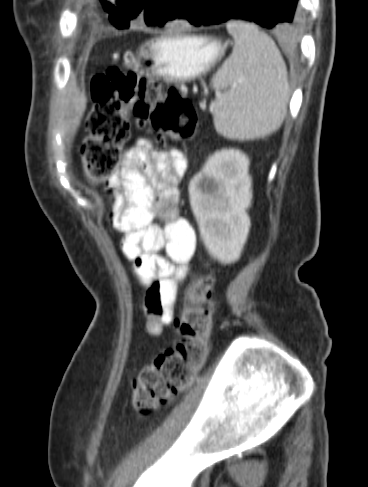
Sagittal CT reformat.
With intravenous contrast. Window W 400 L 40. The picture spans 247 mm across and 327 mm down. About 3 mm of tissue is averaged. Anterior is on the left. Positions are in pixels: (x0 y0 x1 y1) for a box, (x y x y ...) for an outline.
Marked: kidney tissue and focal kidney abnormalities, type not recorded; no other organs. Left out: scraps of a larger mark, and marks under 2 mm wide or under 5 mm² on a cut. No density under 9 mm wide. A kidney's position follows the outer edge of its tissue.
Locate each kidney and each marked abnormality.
Left kidney (187 148 254 266).
Focal lesion of the left kidney, anterior part, 14 by 12 mm, at (197 175 219 195); mean about 25 HU, hypodense to the adjacent parenchyma (115 HU).